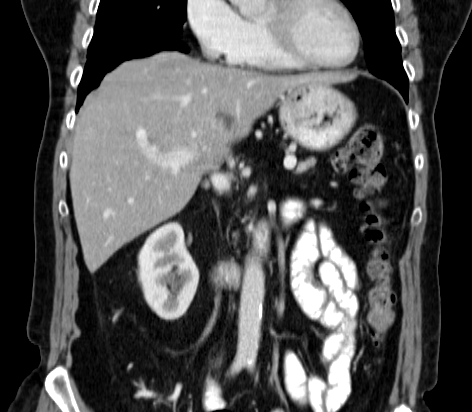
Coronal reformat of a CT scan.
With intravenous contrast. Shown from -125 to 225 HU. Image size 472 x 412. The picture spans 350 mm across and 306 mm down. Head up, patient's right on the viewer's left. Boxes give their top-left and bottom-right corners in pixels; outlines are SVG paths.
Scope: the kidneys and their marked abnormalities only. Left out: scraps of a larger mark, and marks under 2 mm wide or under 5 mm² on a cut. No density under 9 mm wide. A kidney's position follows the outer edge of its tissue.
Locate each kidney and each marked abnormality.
Right kidney tissue: x1=136 y1=222 x2=201 y2=323. No left kidney on this image.
No focal abnormality is recorded in the right kidney on this cut.